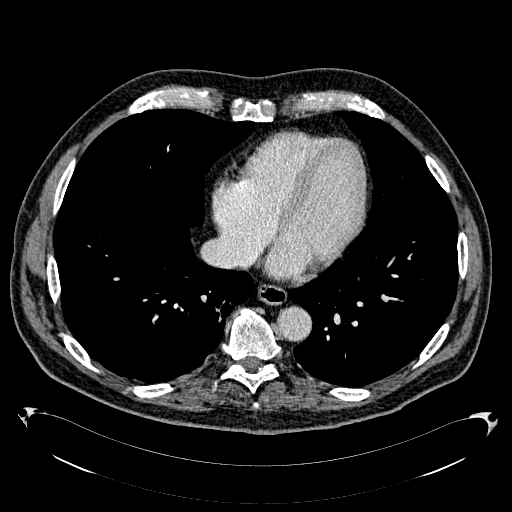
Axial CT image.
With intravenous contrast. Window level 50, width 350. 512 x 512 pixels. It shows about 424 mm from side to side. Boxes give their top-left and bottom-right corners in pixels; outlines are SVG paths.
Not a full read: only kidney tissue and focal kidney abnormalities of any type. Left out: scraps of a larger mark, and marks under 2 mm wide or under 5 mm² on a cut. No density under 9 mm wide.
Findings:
No kidney is on this slice, which lies roughly 9 cm above the level of the kidney.